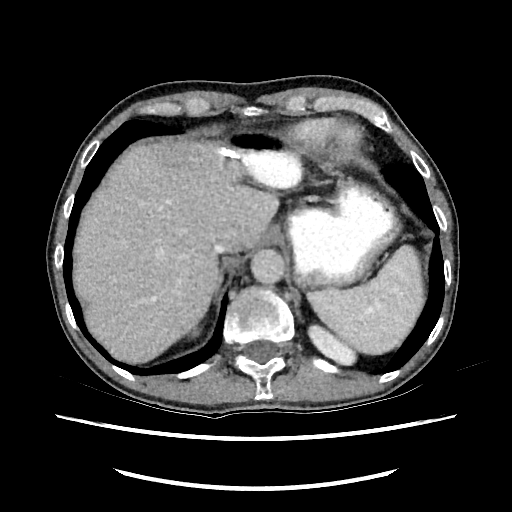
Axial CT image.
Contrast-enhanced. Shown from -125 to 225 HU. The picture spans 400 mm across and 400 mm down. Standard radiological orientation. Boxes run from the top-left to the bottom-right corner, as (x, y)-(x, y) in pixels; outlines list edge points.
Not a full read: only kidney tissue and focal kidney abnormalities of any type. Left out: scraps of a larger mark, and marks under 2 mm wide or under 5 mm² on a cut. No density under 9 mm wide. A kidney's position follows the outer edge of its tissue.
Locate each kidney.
Right kidney (191, 328)-(201, 339). Left kidney tissue: (307, 323)-(358, 368); the slice crosses its upper third.
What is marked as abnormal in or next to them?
No abnormality is recorded in either kidney on this cut.